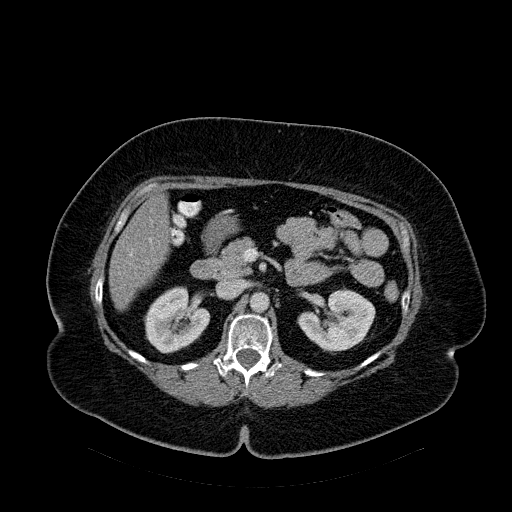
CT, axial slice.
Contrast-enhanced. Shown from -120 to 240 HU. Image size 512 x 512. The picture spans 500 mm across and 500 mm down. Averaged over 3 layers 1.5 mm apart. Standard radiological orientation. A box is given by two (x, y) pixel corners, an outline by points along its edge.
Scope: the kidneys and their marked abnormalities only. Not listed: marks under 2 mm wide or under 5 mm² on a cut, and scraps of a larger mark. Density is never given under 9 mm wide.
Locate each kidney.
Right kidney (143, 286)-(212, 355). Left kidney tissue: (297, 289)-(377, 353); the slice crosses its interpolar region.
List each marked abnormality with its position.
No focal abnormality is marked in either kidney on this image.